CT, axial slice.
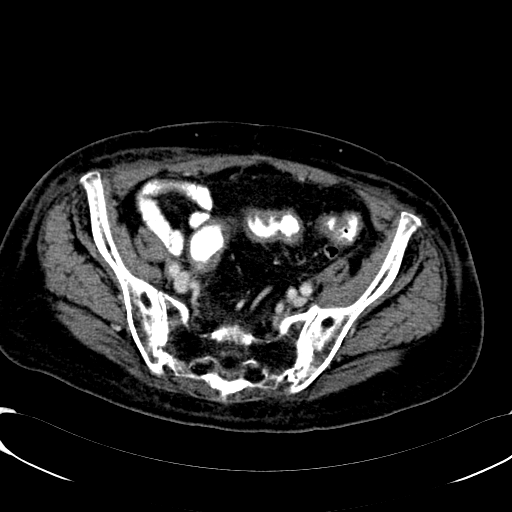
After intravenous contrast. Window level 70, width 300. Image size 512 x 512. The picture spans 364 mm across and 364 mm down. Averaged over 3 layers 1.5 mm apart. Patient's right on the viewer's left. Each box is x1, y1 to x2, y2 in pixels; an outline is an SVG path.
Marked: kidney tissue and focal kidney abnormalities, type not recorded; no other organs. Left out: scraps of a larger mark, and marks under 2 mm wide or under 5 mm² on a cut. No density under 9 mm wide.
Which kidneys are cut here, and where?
The slice lies below the level of the kidneys, by roughly 8 cm; no kidney tissue is cut.
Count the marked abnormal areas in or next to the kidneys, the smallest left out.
None.